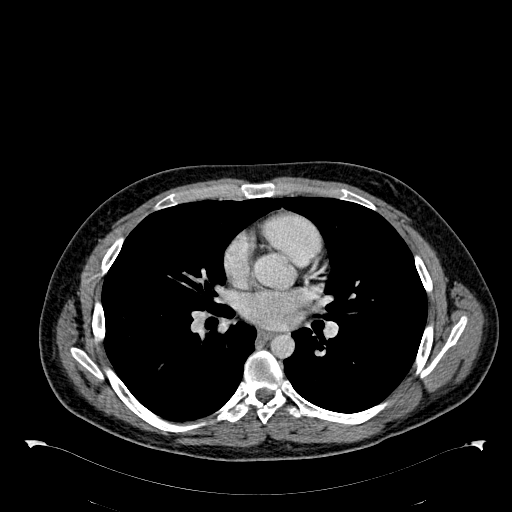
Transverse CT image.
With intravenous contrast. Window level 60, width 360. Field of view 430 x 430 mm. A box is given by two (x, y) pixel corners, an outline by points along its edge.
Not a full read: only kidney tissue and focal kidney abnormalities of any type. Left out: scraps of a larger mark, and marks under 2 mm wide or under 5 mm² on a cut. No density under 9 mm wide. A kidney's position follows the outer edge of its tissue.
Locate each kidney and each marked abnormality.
No kidney is on this slice, which lies roughly 14 cm above the level of the kidneys.